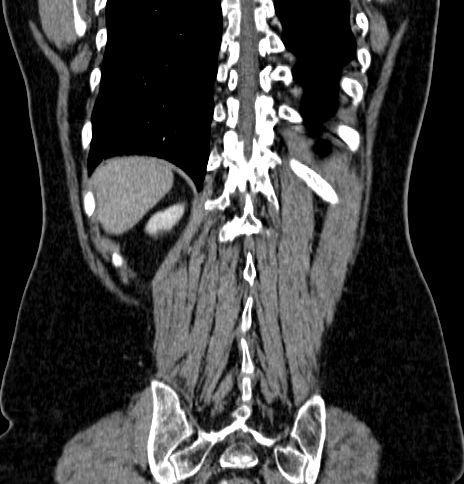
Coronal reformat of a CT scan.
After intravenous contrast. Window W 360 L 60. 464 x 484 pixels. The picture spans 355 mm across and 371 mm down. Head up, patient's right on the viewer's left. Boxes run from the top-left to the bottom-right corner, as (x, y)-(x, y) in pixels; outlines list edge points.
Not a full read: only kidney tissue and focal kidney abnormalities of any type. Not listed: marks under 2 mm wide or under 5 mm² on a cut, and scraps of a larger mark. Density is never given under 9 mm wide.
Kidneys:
Right kidney (143, 202)-(185, 237). The left kidney is not seen on this cut.
The right kidney shows no marked focal abnormality here.